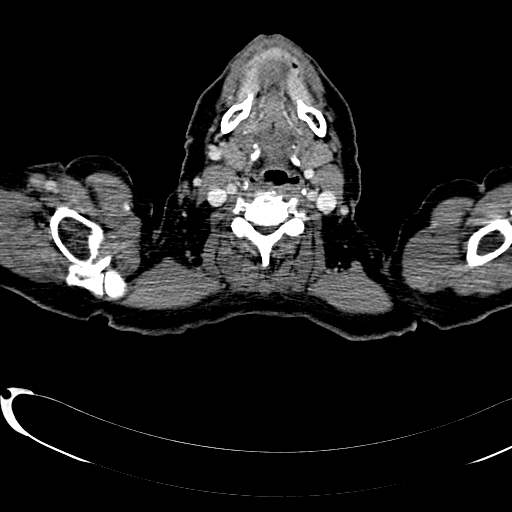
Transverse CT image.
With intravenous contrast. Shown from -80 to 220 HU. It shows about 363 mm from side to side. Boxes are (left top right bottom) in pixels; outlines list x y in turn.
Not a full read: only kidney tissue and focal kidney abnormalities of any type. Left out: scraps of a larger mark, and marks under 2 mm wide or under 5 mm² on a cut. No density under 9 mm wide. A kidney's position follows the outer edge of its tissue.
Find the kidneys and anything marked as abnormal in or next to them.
The slice lies above the level of the kidneys, by about 29 cm; no kidney tissue is cut.